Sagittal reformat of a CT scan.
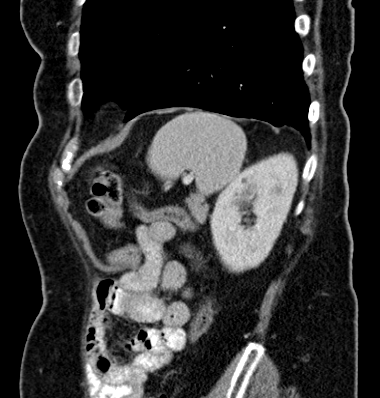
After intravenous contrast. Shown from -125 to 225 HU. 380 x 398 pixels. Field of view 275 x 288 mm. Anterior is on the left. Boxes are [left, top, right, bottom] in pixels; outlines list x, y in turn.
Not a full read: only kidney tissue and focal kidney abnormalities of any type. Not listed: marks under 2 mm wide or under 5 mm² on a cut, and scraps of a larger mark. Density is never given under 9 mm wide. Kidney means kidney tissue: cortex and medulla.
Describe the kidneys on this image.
Left kidney tissue: [208, 151, 300, 274].
Focal abnormality of the left kidney, at [240, 177, 247, 184]; smaller than 5 mm in this plane.